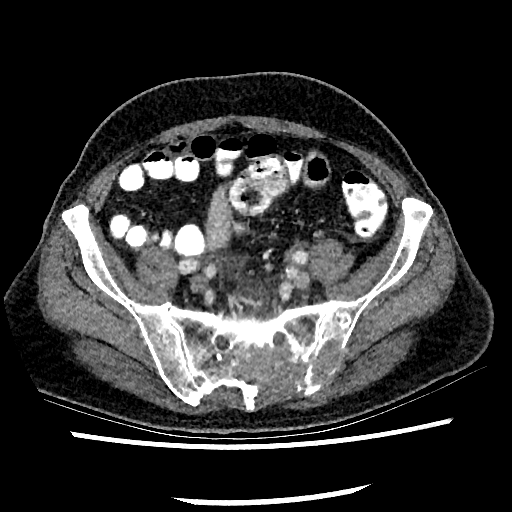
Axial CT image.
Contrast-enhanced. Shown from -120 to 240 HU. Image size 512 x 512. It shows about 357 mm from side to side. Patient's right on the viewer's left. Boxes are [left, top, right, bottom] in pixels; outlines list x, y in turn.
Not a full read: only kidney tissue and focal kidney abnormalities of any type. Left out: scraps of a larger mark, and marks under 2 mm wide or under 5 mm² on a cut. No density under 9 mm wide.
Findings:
No kidney is on this slice, which lies roughly 3 cm below the level of the kidneys.